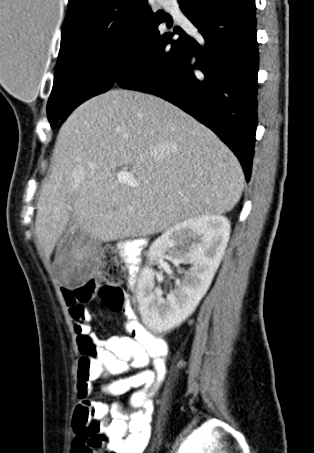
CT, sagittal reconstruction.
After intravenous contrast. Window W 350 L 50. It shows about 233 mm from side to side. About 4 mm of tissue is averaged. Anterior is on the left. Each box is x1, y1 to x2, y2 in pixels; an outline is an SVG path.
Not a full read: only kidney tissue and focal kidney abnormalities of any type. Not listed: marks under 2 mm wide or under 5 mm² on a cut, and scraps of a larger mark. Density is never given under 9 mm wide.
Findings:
Right kidney tissue: outline M207 213H214L225 216L230 222L229 240L223 253L222 261L219 264L217 272L214 275L211 284L200 300L195 311L183 323L166 332L150 330L146 327L140 315L139 304L136 295L138 279L146 264L149 250L153 242L171 226L186 219Z.
Abnormality of the right kidney, at x1=184 y1=228 x2=192 y2=239; seen only at its margin on this cut.